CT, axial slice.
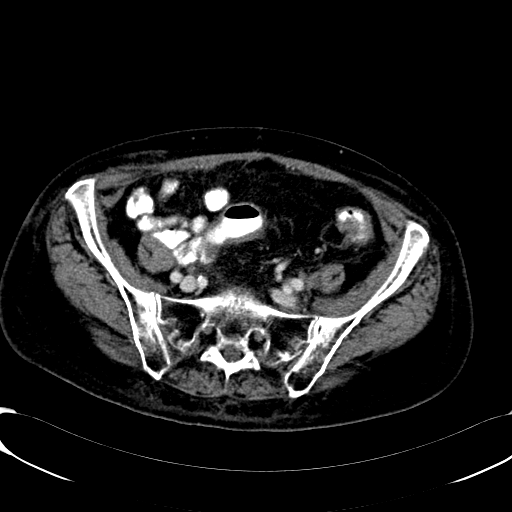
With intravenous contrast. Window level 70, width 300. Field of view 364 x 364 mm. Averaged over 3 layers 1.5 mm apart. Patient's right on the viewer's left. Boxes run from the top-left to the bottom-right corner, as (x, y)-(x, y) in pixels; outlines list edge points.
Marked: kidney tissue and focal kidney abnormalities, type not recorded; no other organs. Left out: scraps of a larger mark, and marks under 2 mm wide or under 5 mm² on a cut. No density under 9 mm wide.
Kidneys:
The slice lies below the level of the kidneys, by roughly 6 cm; no kidney tissue is cut.